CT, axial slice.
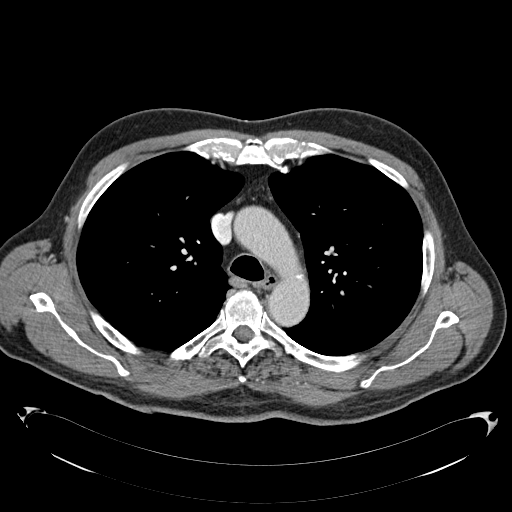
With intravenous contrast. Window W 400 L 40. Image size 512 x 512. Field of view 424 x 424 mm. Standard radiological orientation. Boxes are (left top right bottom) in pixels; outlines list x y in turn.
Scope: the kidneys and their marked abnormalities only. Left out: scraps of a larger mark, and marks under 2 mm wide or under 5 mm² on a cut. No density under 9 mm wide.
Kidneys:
The slice lies above the level of the kidney, by about 19 cm; no kidney tissue is cut.